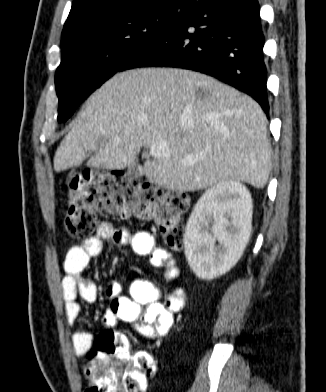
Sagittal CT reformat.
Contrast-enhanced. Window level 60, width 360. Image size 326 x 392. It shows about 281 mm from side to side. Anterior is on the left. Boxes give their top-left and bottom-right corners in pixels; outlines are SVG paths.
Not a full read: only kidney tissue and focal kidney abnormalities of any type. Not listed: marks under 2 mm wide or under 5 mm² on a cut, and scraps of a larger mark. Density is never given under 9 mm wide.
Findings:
Right kidney tissue: x1=182 y1=177 x2=254 y2=282.
No focal abnormality is marked in the right kidney on this image.